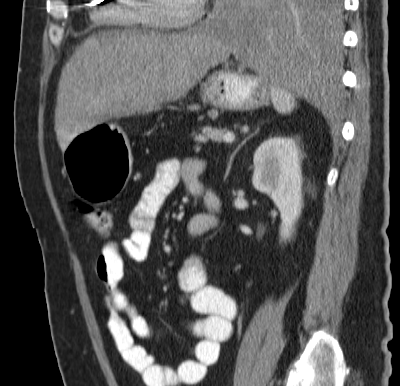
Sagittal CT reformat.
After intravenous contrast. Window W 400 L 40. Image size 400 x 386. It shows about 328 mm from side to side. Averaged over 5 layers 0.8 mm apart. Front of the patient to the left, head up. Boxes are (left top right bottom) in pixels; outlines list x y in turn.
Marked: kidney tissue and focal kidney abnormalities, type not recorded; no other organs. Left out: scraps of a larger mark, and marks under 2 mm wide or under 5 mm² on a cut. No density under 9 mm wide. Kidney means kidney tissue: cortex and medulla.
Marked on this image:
Left kidney tissue: (250 134 304 243).
The left kidney has a lesion of 13 x 9 mm, posterior part, at (304 182 318 199); average density -10 HU, darker than the nearby kidney tissue (about 110 HU).